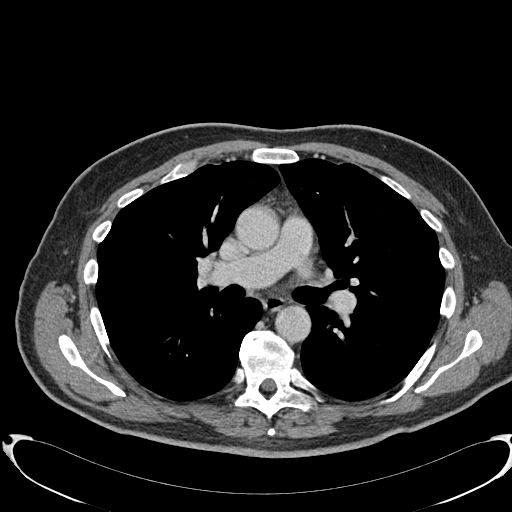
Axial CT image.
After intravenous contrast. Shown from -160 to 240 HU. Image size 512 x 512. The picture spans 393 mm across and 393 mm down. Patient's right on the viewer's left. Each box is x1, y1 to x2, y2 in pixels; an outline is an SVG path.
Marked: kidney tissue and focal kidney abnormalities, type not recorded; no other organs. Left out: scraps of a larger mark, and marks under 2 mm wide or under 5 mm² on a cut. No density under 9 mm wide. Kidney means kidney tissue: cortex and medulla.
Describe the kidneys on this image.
The slice lies above the level of the kidneys, by about 17 cm; no kidney tissue is cut.